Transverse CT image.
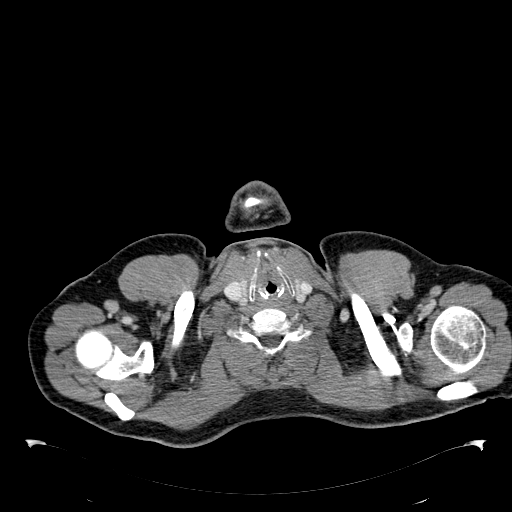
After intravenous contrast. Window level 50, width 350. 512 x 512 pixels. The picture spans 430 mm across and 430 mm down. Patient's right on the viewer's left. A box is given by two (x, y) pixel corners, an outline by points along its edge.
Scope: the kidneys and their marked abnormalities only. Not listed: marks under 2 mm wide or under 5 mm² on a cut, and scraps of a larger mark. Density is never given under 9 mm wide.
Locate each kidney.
The slice lies above the level of the kidneys, by roughly 29 cm; no kidney tissue is cut.
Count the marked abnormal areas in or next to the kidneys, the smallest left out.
None.